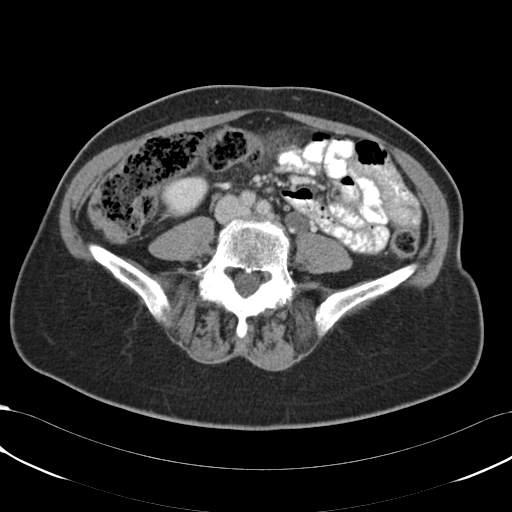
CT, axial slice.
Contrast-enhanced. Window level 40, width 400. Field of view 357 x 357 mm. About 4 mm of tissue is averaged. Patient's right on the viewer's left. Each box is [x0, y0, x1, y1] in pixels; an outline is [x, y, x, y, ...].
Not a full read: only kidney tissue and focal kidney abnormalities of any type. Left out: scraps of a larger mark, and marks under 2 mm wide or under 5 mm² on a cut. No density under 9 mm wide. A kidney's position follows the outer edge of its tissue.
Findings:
Right kidney tissue: outline [184, 178, 204, 179, 207, 182, 207, 191, 205, 192, 201, 201, 194, 208, 190, 209, 189, 211, 183, 214, 177, 214, 172, 211, 166, 204, 165, 190, 174, 182], cut through its lower pole. No left kidney on this image.
No focal abnormality is marked in the right kidney on this image.